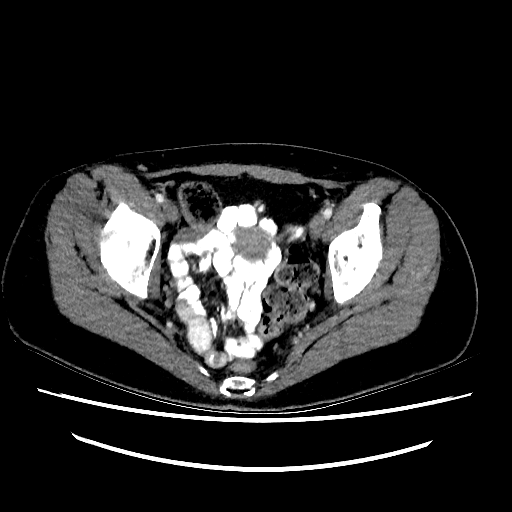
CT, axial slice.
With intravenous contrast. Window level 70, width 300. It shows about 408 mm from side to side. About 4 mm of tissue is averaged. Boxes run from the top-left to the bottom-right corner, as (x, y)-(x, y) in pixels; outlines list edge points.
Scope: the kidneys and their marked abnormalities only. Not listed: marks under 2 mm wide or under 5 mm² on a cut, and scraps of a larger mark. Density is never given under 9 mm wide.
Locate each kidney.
This slice is roughly 16 cm below the level of the kidneys and shows no kidney.
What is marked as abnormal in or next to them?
None.